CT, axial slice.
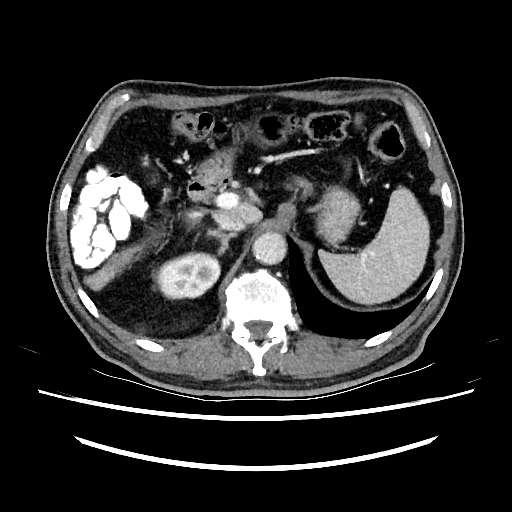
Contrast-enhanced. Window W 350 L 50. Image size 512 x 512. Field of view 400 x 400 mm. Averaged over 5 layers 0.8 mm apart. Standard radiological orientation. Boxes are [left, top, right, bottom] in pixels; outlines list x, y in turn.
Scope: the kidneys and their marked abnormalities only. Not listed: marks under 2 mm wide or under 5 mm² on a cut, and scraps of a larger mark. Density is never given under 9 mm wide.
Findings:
The right renal parenchyma is at [156, 251, 222, 300], at the level of its upper pole. The left kidney is not seen on this cut.
No focal abnormality is marked in the right kidney on this image.